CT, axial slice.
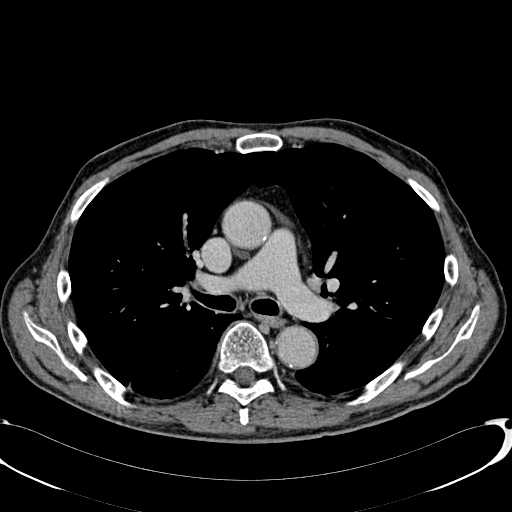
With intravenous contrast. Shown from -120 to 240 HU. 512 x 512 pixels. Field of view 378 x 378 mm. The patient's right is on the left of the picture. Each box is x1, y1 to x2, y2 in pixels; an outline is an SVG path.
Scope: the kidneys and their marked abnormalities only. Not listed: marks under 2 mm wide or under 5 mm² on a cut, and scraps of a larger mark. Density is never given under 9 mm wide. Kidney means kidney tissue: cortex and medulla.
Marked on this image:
This slice is about 18 cm above the level of the kidneys and shows no kidney.